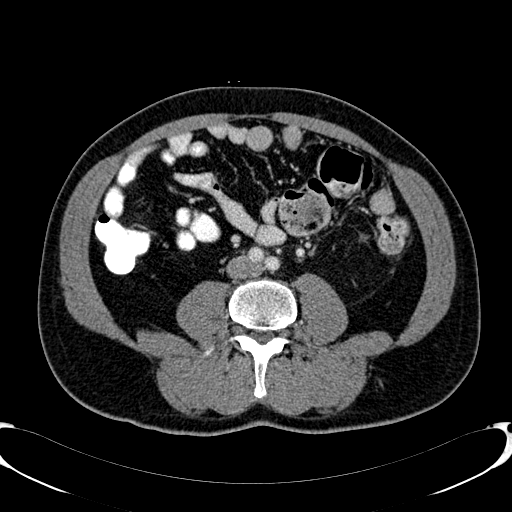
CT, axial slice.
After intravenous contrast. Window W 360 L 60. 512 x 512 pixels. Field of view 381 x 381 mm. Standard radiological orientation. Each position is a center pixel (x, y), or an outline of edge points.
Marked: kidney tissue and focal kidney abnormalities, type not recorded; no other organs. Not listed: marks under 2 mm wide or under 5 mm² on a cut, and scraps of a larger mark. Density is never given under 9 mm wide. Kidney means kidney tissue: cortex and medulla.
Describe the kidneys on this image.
No kidney is on this slice, which lies less than 3 cm below the level of the kidneys.